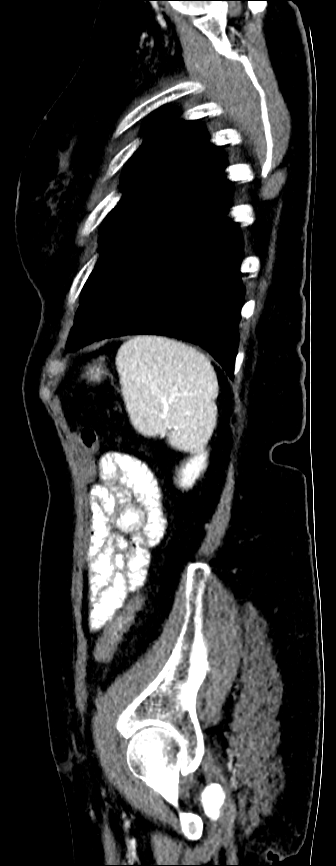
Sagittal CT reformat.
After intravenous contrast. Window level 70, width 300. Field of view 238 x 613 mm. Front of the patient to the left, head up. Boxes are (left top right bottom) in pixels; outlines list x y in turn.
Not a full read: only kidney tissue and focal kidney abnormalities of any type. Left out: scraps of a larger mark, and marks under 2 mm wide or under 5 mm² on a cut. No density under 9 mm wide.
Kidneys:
Left kidney tissue: outline (206 450 208 452 208 463 207 465 202 471 195 483 189 488 182 487 179 483 179 473 183 464 190 457).
No focal abnormality is recorded in the left kidney on this cut.